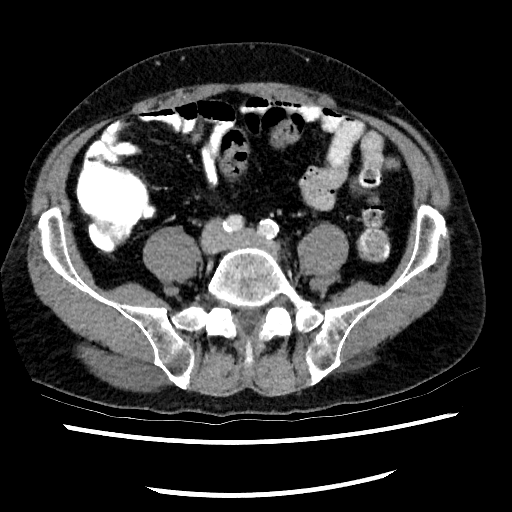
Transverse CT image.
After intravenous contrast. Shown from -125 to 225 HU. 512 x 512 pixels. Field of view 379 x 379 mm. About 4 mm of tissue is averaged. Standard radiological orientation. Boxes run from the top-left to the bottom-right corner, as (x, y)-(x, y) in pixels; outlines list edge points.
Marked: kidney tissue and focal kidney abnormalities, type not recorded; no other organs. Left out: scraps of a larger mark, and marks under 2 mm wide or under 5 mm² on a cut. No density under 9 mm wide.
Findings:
No kidney is on this slice, which lies roughly 7 cm below the level of the kidneys.